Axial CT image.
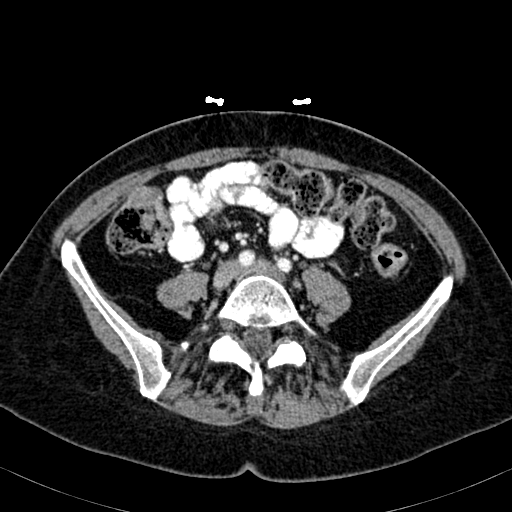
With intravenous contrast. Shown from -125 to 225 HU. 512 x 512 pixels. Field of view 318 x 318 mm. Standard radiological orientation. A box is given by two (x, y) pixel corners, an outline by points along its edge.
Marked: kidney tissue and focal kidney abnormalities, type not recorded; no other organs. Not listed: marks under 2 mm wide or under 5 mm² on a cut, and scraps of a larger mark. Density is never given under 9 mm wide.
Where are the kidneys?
No kidney is on this slice, which lies roughly 6 cm below the level of the kidneys.
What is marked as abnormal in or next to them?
None.